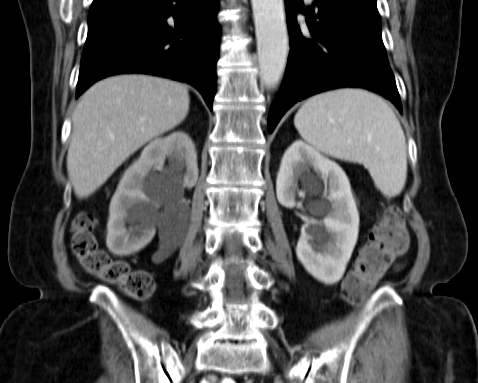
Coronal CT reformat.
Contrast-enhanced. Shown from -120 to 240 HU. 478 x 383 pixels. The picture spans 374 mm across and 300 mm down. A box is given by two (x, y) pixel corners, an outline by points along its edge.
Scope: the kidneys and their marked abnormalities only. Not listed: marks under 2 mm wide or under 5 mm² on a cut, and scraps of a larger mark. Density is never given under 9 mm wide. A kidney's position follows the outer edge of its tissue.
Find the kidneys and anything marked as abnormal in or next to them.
Right kidney tissue: (104, 129)-(200, 258). The left renal parenchyma is at (274, 138)-(361, 287).
No focal abnormality is marked in either kidney on this image.